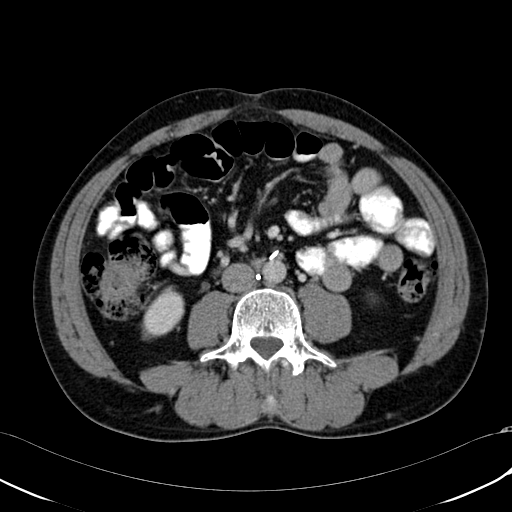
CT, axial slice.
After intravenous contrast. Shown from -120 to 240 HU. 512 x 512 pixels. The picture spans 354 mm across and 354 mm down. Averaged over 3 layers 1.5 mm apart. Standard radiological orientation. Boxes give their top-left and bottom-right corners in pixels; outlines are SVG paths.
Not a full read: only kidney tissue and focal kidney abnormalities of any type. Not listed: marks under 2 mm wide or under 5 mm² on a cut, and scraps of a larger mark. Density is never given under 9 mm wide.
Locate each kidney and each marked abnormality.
Right kidney tissue: outline M169 290L177 293L183 300V315L174 328L167 334H152L146 330L144 323L145 313L160 294Z, at the level of its lower pole. The left kidney ends at about this level.
No focal lesion is recorded in the right kidney on this cut.